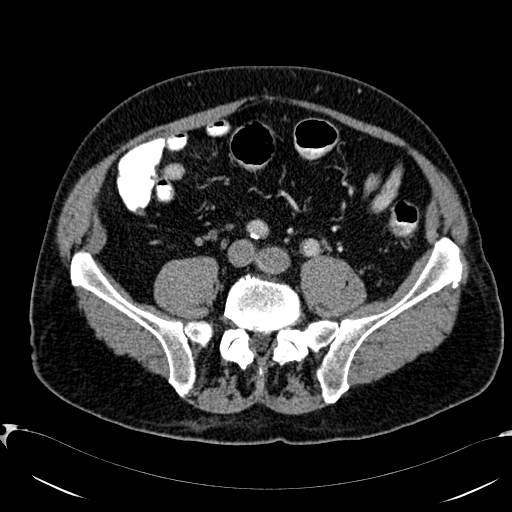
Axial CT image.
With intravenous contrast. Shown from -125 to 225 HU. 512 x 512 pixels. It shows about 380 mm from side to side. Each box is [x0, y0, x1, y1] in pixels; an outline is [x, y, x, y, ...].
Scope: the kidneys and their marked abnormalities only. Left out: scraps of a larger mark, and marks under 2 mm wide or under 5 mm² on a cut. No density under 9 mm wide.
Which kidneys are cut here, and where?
This slice is about 6 cm below the level of the kidney and shows no kidney.
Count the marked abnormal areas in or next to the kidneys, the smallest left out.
None.